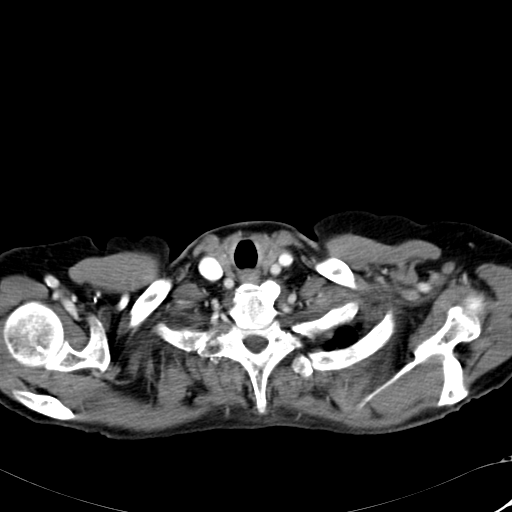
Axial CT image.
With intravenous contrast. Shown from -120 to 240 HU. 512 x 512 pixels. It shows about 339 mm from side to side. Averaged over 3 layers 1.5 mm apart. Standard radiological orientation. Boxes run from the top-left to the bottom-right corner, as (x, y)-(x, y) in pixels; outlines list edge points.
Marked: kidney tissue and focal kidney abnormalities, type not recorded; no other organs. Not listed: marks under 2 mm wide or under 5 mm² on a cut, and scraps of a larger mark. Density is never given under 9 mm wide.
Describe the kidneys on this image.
This slice is roughly 27 cm above the level of the kidney and shows no kidney.